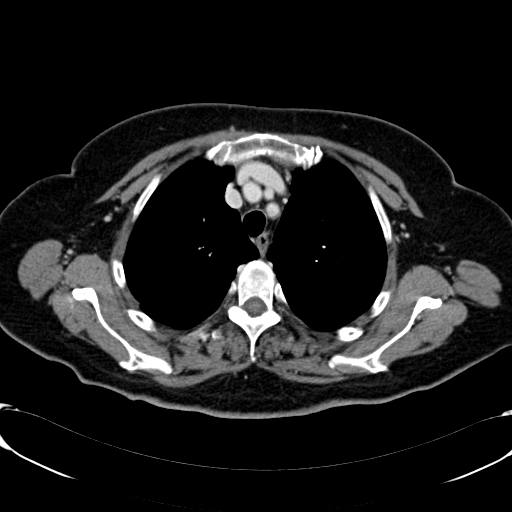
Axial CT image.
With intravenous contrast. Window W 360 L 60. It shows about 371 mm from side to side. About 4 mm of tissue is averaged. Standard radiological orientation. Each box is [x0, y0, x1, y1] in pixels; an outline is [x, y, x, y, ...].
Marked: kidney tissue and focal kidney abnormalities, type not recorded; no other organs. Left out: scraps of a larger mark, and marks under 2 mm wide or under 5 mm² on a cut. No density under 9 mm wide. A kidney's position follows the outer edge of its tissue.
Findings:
This slice is roughly 19 cm above the level of the kidneys and shows no kidney.